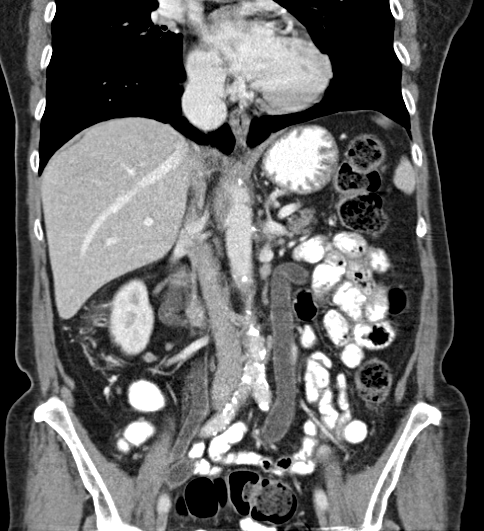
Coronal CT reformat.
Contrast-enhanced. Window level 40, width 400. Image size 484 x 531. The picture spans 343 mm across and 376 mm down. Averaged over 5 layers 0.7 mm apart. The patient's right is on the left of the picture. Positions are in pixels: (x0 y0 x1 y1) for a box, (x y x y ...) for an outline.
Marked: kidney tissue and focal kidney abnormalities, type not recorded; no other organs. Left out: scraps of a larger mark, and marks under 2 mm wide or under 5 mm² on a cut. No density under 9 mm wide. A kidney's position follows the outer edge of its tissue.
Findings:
Right kidney (110 279 155 357). No left kidney on this image.
The right kidney shows no marked focal abnormality here.